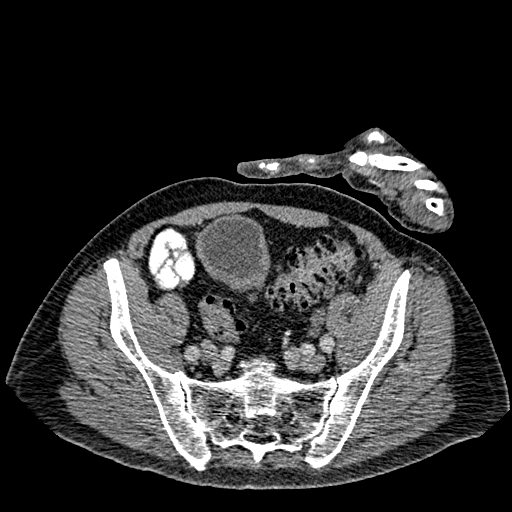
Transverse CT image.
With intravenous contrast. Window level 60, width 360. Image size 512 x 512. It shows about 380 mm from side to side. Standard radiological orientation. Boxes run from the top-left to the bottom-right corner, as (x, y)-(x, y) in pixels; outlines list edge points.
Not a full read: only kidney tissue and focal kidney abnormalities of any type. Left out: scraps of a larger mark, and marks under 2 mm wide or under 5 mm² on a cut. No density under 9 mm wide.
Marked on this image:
The slice lies below the level of the kidney, by about 8 cm; no kidney tissue is cut.